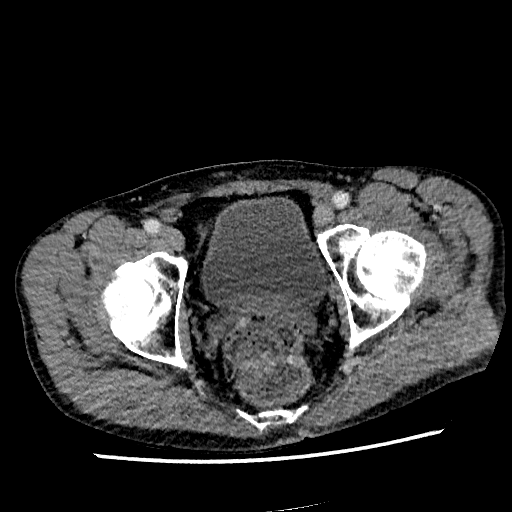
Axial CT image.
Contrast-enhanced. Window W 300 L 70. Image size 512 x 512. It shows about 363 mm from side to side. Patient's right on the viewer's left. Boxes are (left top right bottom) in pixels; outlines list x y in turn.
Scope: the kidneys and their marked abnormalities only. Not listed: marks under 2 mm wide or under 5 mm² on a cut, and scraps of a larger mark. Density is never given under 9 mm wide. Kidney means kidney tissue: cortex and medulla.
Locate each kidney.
The slice lies below the level of the kidneys, by about 14 cm; no kidney tissue is cut.
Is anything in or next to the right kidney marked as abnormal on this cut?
No.
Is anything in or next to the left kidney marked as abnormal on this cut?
No.